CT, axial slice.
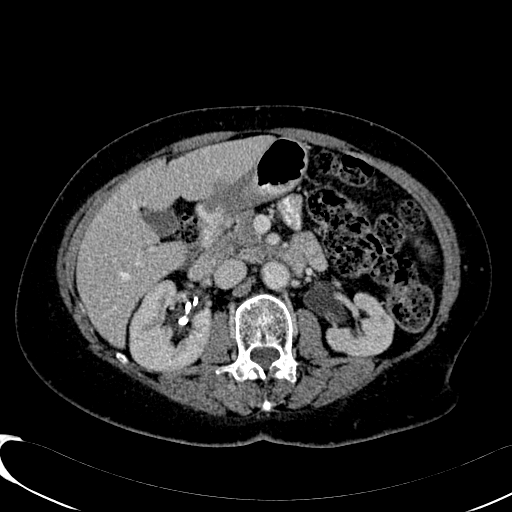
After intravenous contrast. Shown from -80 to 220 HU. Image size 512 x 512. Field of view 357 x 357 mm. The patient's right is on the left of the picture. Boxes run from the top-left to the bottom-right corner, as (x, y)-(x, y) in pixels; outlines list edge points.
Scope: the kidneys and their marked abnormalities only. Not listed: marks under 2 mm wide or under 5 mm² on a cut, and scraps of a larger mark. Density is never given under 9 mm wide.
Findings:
Right kidney tissue: (128, 279)-(213, 372), at the level of its mid portion. The left renal parenchyma is at (324, 291)-(396, 358), cut through its mid portion.
No abnormality is recorded in either kidney on this cut.